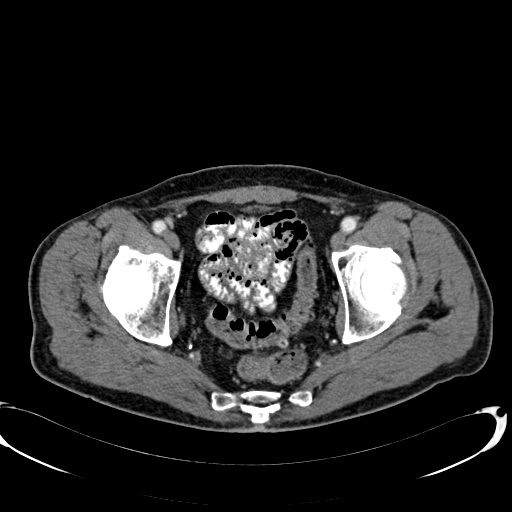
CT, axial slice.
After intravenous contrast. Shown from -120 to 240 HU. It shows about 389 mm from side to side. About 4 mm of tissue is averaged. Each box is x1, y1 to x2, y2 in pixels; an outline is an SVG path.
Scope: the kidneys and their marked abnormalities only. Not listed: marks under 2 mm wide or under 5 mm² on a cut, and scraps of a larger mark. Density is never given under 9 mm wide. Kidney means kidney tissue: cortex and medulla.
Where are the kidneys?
This slice is roughly 15 cm below the level of the kidney and shows no kidney.
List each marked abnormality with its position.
None.